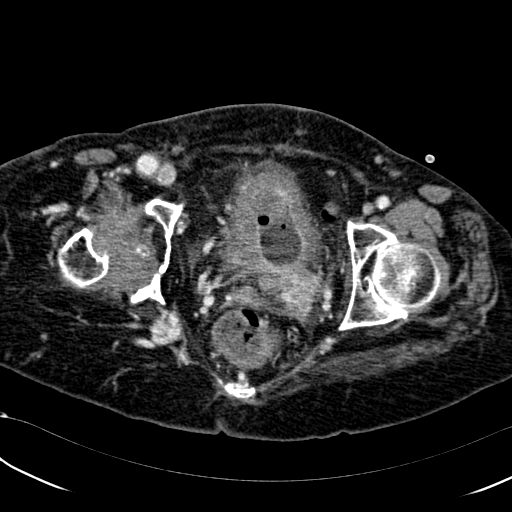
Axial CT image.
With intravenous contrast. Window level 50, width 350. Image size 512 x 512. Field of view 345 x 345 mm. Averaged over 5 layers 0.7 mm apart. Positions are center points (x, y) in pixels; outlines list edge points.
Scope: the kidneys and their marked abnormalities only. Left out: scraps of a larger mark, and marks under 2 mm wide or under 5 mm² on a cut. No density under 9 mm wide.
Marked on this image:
This slice is roughly 17 cm below the level of the kidney and shows no kidney.